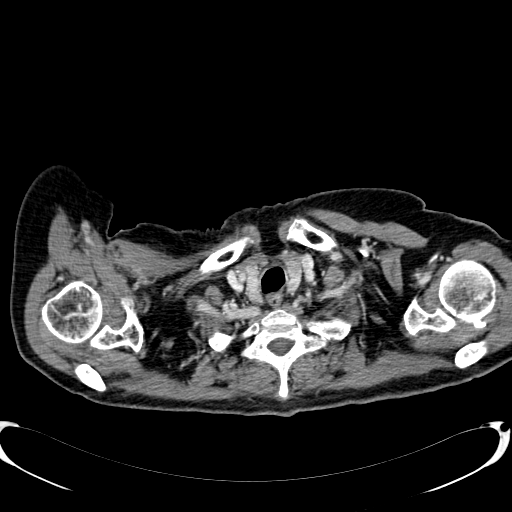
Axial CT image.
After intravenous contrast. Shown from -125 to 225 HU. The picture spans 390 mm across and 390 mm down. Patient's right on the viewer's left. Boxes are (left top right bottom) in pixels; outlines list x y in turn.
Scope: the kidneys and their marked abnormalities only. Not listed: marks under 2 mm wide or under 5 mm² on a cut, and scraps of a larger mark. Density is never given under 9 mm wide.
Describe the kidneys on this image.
The slice lies above the level of the kidney, by roughly 26 cm; no kidney tissue is cut.